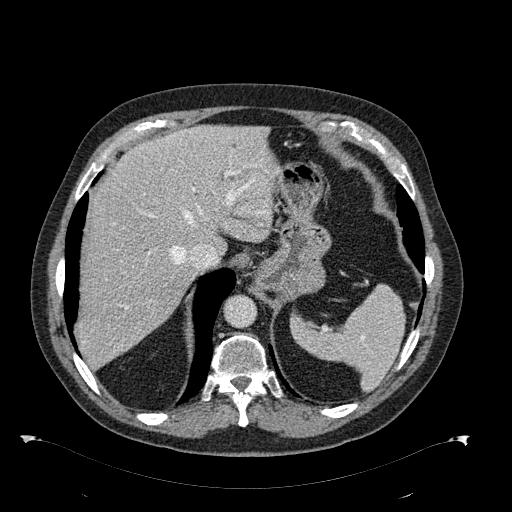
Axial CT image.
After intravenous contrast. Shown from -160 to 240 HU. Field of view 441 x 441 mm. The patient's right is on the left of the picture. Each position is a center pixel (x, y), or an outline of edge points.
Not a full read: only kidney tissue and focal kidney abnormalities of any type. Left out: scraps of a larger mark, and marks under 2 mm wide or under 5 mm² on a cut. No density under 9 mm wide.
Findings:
No kidney is on this slice, which lies less than 3 cm above the level of the kidneys.